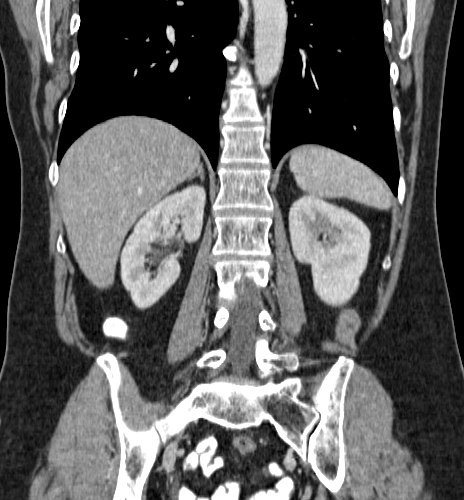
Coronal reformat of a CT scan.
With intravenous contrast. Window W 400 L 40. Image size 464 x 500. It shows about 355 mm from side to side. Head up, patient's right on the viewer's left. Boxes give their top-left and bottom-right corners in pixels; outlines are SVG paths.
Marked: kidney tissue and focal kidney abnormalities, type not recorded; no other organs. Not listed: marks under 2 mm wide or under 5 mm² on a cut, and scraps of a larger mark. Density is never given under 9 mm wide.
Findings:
Right kidney tissue: x1=119 y1=185 x2=208 y2=310. Left kidney x1=287 y1=194 x2=373 y2=310.
No focal abnormality is marked in either kidney on this image.